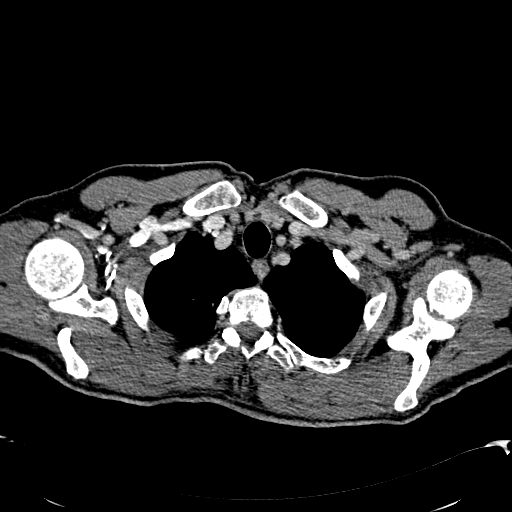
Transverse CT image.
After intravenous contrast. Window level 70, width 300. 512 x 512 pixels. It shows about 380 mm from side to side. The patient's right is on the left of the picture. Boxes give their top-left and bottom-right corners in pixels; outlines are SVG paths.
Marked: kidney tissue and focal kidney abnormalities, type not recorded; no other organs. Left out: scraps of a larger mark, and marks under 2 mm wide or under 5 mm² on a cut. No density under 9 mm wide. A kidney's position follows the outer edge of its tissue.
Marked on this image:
This slice is about 24 cm above the level of the kidneys and shows no kidney.